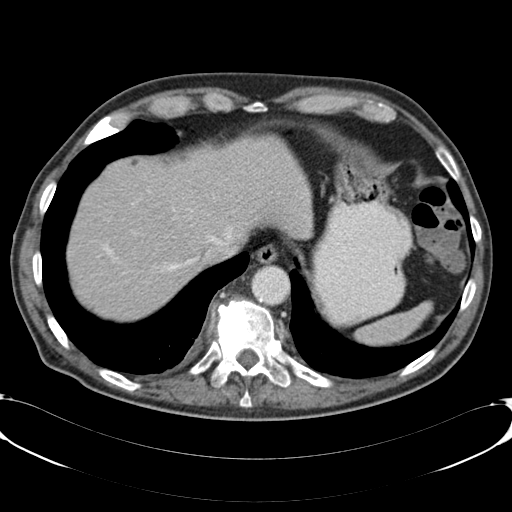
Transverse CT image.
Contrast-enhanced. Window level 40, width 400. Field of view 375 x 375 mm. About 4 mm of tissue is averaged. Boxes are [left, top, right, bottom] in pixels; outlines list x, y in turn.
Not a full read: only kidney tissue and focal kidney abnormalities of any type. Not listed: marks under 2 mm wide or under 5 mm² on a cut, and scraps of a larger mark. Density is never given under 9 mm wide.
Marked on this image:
No kidney is on this slice, which lies roughly 5 cm above the level of the kidneys.